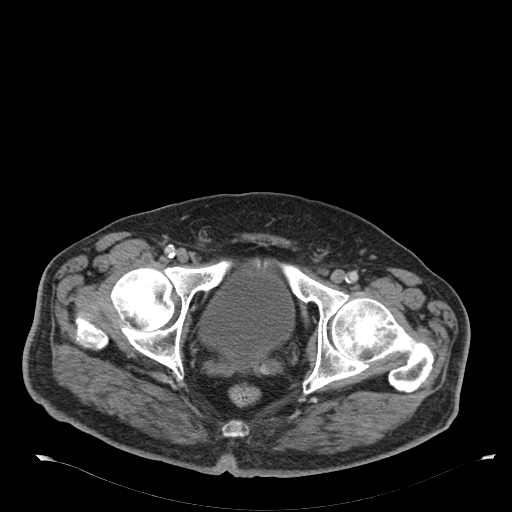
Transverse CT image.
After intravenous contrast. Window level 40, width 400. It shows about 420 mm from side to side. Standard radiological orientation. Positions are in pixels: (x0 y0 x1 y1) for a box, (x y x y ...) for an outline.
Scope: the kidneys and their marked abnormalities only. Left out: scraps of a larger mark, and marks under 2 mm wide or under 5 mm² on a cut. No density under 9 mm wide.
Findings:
This slice is about 19 cm below the level of the kidneys and shows no kidney.